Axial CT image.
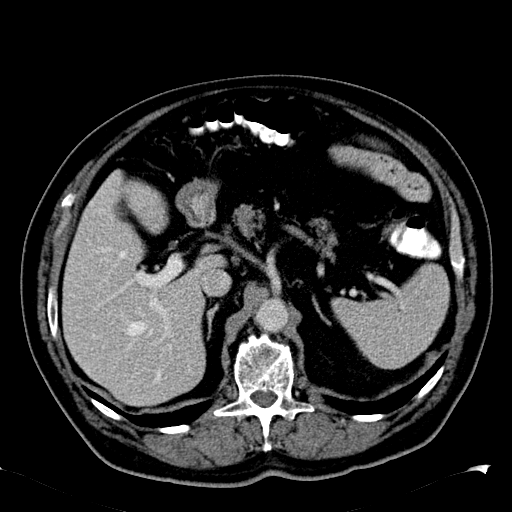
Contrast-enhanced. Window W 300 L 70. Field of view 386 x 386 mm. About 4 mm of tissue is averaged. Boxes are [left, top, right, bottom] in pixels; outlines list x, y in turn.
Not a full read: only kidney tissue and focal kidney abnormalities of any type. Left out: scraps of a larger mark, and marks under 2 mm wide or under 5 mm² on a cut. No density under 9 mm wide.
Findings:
No kidney is on this slice, which lies less than 3 cm above the level of the kidney.